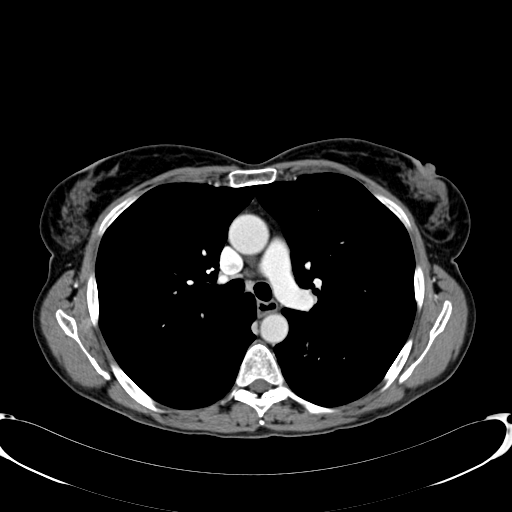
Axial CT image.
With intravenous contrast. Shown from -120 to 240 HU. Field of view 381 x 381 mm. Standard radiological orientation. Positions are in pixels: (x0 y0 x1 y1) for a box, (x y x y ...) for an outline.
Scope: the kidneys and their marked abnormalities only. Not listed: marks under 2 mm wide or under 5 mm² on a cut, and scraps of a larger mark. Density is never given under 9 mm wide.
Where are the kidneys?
This slice is about 16 cm above the level of the kidneys and shows no kidney.
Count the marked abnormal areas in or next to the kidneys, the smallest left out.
None.